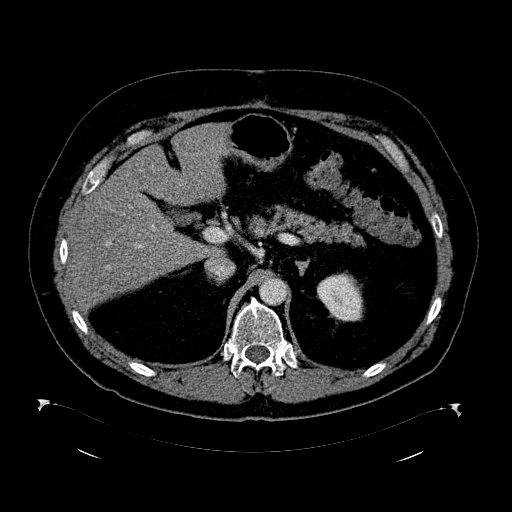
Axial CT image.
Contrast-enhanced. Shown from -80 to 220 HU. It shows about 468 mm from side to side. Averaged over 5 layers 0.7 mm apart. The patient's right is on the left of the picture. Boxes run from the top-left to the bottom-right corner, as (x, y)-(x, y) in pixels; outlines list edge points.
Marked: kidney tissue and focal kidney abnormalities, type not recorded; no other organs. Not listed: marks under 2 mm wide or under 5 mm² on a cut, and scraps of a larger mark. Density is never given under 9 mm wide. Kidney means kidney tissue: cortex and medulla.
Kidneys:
The right kidney is not seen on this cut. Left kidney tissue: outline (336, 274) (342, 274) (351, 277) (361, 292) (363, 302) (363, 314) (362, 317) (357, 321) (345, 322) (333, 317) (325, 307) (318, 294) (318, 284) (323, 279); the slice crosses its upper third.
No focal abnormality is marked in the left kidney on this image.